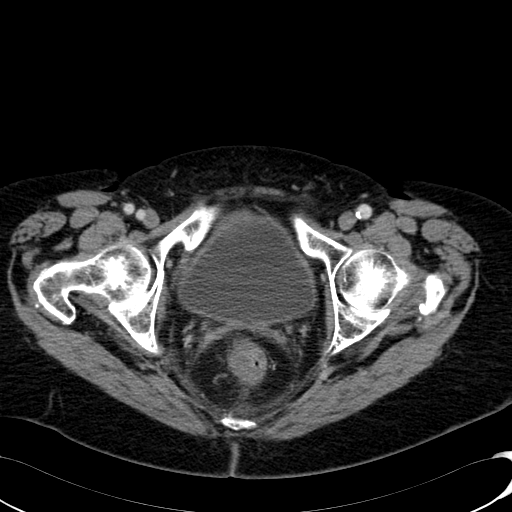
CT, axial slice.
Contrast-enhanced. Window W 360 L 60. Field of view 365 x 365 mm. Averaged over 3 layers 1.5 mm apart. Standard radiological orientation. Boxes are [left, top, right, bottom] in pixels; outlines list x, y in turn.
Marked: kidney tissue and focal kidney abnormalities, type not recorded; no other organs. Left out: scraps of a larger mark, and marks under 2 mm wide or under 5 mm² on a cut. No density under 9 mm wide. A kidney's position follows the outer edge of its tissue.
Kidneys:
This slice is about 14 cm below the level of the kidneys and shows no kidney.